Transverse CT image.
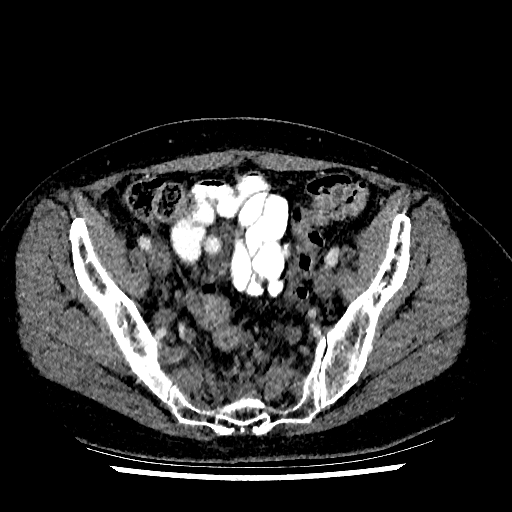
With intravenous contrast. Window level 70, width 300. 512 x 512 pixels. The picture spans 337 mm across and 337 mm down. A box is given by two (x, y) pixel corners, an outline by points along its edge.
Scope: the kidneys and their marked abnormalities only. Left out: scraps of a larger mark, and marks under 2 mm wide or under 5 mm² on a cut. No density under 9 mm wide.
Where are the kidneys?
This slice is about 12 cm below the level of the kidneys and shows no kidney.
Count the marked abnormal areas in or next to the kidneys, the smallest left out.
None.